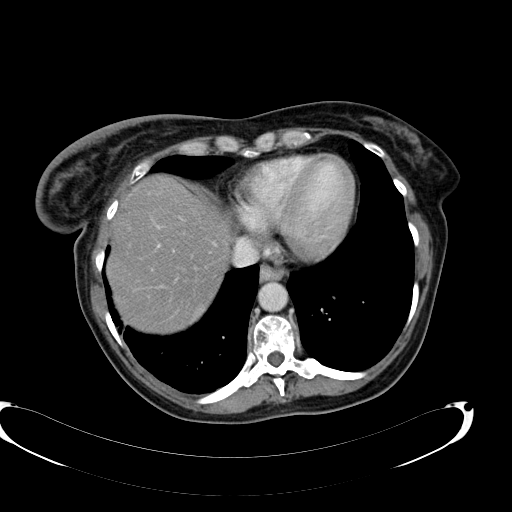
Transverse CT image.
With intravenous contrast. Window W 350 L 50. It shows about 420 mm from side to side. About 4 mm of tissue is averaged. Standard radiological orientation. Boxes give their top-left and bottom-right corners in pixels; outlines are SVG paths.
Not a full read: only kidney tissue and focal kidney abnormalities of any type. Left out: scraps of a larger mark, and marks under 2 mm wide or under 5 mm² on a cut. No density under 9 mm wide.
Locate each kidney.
This slice is about 5 cm above the level of the kidneys and shows no kidney.
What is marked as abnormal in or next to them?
None.